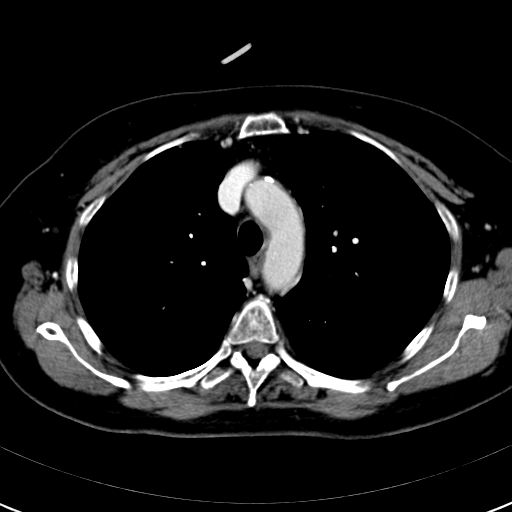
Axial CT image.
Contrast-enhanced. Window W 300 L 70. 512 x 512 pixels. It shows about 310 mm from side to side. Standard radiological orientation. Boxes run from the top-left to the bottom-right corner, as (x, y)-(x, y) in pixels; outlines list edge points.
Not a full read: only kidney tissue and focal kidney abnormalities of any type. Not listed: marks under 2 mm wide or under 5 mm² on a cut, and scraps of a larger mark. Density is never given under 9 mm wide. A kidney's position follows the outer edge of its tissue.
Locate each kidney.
No kidney is on this slice, which lies about 17 cm above the level of the kidneys.
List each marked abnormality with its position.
None.